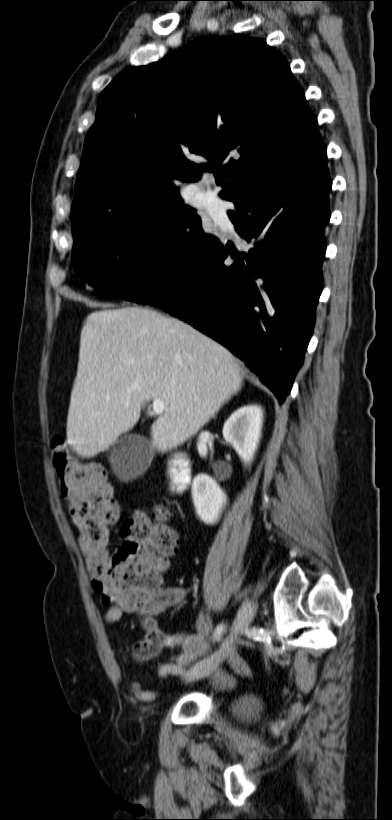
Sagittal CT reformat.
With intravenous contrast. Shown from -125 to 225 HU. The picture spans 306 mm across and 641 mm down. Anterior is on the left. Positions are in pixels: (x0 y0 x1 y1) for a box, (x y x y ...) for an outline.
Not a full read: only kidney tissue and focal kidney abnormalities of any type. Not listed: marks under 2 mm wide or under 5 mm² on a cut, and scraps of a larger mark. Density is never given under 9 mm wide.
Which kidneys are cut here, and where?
Right kidney tissue: in two parts, outline (200 473 206 473 212 476 217 481 226 497 226 502 221 510 219 517 217 521 214 523 206 523 200 518 197 514 192 497 192 484 195 477) and outline (253 404 259 406 262 411 263 419 258 446 252 460 244 461 224 439 223 427 227 419 235 411 246 405).
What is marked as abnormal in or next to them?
No focal lesion is recorded in the right kidney on this cut.